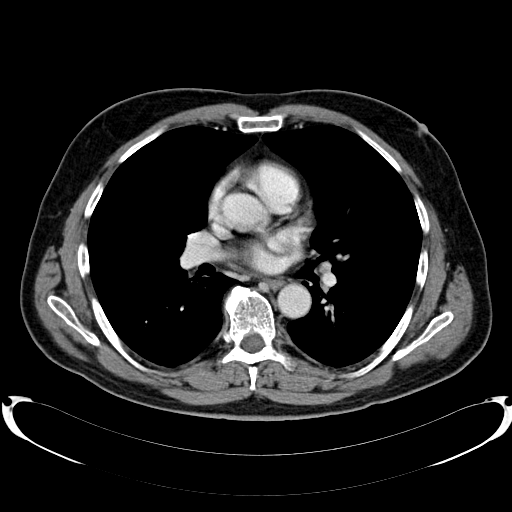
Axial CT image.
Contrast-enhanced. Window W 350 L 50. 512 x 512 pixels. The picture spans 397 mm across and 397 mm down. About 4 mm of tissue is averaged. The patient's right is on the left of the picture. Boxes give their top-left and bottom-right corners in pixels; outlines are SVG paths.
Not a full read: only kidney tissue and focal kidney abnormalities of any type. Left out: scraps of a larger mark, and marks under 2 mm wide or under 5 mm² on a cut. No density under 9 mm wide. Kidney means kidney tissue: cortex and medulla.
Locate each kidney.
No kidney is on this slice, which lies roughly 15 cm above the level of the kidneys.
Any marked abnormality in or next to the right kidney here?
No.
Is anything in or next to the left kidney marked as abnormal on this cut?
No.